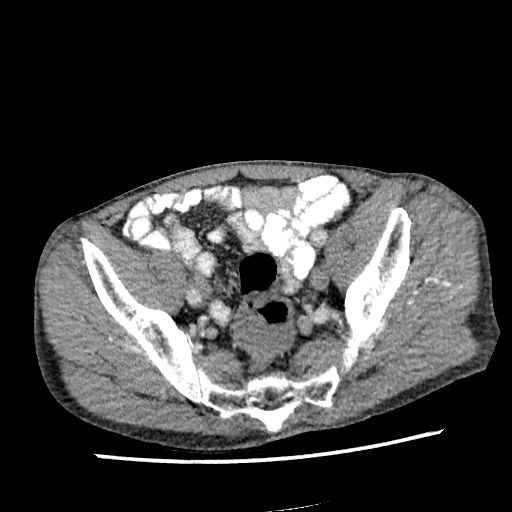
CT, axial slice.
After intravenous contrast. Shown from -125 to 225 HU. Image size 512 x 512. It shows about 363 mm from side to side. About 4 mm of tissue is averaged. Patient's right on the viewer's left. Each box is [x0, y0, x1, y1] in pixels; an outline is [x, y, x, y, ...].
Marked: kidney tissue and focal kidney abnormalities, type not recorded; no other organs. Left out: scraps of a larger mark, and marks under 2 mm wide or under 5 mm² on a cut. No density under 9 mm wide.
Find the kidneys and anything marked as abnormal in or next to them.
This slice is roughly 9 cm below the level of the kidneys and shows no kidney.